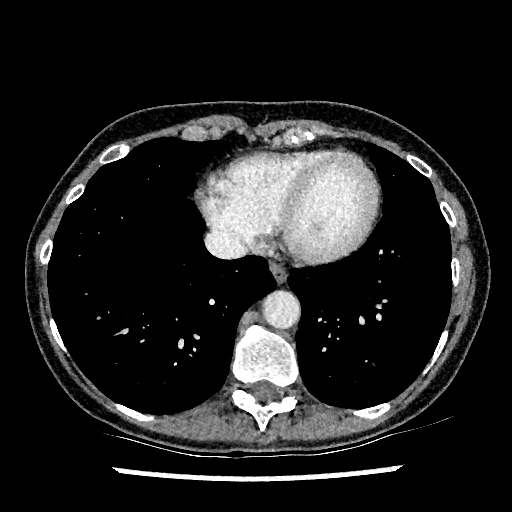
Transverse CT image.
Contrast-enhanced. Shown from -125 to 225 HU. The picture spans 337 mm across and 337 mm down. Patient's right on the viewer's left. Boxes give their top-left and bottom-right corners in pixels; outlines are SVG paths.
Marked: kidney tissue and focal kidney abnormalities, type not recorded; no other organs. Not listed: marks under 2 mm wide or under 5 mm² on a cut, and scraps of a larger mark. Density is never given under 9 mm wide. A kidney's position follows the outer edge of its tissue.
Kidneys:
This slice is about 5 cm above the level of the kidneys and shows no kidney.